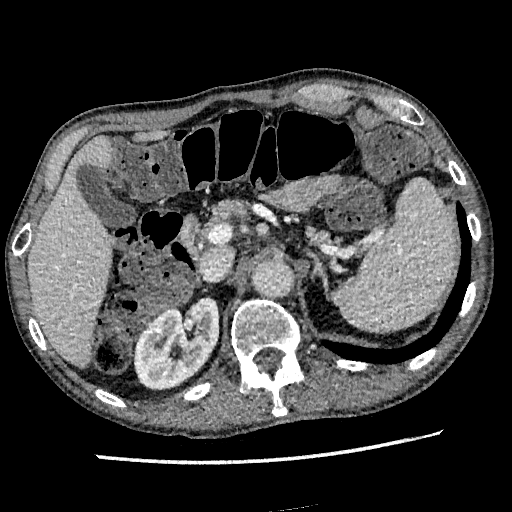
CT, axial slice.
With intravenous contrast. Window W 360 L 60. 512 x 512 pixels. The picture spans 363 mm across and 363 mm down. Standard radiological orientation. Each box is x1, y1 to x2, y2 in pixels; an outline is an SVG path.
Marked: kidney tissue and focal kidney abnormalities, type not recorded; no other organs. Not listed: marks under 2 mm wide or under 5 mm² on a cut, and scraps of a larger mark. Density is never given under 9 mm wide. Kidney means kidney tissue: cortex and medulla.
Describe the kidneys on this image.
The right renal parenchyma is at x1=132 y1=296 x2=221 y2=392; the slice crosses its middle third. No left kidney on this image.
No focal abnormality is marked in the right kidney on this image.